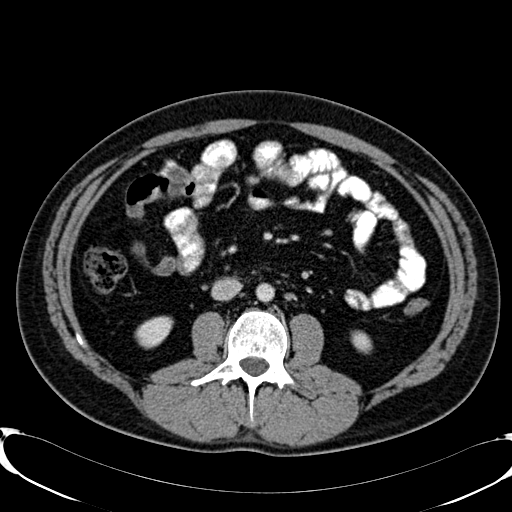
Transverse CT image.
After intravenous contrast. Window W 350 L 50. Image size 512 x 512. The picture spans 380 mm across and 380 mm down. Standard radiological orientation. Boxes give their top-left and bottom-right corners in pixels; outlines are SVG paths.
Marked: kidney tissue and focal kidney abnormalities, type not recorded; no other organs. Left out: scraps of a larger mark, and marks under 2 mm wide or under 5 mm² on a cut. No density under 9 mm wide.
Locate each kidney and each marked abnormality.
Right kidney x1=135 y1=315 x2=173 y2=348; the slice crosses its lower pole. Left kidney x1=350 y1=330 x2=374 y2=356; the slice crosses its lower pole.
No focal abnormality is marked in either kidney on this image.